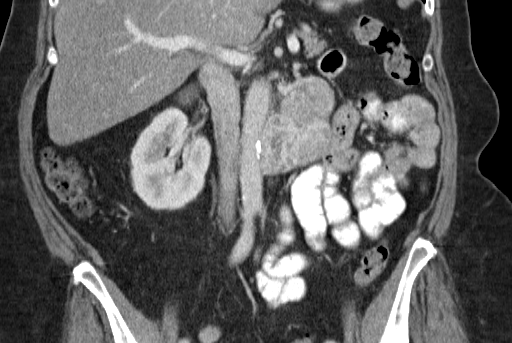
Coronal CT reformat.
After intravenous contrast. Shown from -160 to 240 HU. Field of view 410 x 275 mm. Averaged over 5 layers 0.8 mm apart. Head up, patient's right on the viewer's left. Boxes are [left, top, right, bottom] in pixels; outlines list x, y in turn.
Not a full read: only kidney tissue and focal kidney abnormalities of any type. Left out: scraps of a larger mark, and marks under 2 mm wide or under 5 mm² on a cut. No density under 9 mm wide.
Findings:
Right kidney tissue: outline [171, 108, 177, 108, 183, 111, 186, 115, 186, 122, 182, 134, 180, 136, 179, 146, 176, 144, 174, 146, 170, 145, 167, 153, 164, 156, 165, 161, 168, 166, 169, 163, 171, 149, 171, 173, 178, 174, 180, 172, 193, 143, 200, 138, 207, 140, 210, 143, 210, 157, 203, 177, 203, 182, 199, 191, 187, 204, 176, 208, 155, 210, 148, 204, 145, 204, 144, 201, 136, 193, 132, 177, 132, 151, 133, 147, 145, 128, 157, 117]. The left kidney is not seen on this cut.